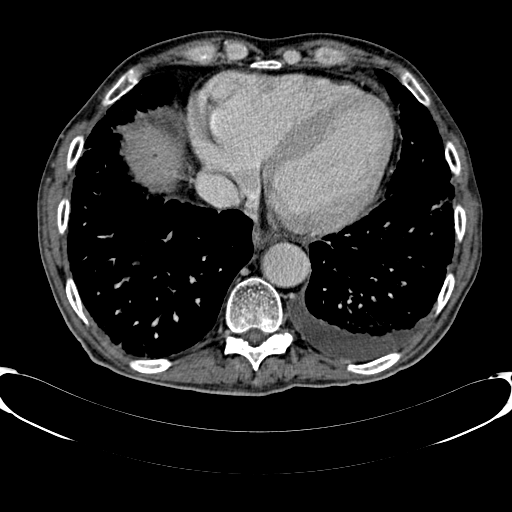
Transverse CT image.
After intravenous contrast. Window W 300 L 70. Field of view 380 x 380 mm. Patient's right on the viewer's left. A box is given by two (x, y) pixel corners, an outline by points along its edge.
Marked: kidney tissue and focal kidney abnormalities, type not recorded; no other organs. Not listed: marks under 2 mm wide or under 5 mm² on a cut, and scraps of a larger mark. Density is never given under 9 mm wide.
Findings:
This slice is about 5 cm above the level of the kidneys and shows no kidney.